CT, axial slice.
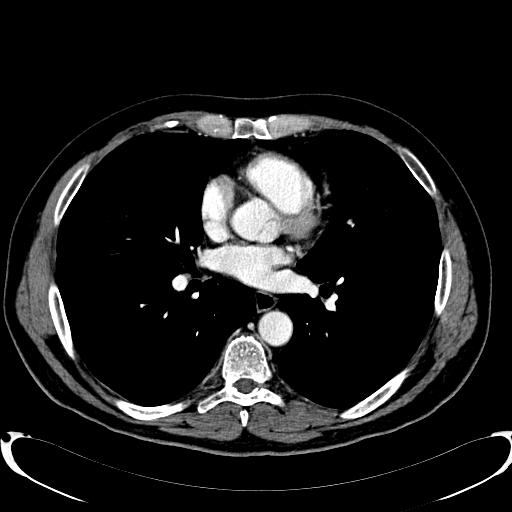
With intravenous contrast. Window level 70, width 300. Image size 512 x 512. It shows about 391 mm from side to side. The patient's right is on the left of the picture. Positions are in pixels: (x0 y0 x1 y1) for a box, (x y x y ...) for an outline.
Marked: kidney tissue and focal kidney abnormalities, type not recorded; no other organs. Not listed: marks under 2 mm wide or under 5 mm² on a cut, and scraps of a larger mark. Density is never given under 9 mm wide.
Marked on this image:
This slice is roughly 15 cm above the level of the kidney and shows no kidney.